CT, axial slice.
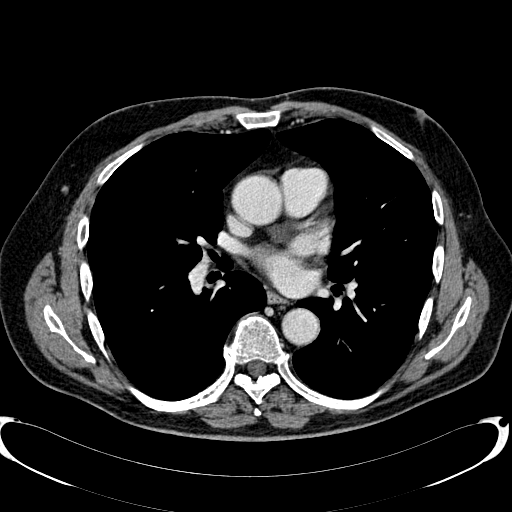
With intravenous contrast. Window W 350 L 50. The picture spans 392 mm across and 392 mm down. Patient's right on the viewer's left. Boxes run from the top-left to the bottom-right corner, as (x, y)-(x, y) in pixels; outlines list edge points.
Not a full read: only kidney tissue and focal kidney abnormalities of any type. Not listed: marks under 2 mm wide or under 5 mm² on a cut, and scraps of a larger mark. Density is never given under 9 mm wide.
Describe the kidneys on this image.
This slice is about 13 cm above the level of the kidneys and shows no kidney.